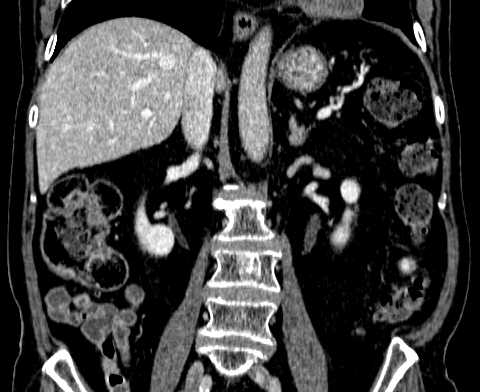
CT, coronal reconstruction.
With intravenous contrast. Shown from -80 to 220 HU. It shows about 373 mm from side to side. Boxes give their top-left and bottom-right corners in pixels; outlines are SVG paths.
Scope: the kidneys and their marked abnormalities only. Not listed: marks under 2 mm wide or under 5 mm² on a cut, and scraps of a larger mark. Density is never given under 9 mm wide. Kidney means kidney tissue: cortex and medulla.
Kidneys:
The right renal parenchyma is at x1=133 y1=206 x2=176 y2=259. Left kidney tissue: x1=330 y1=176 x2=363 y2=249.
No lesion is recorded in either kidney on this cut.